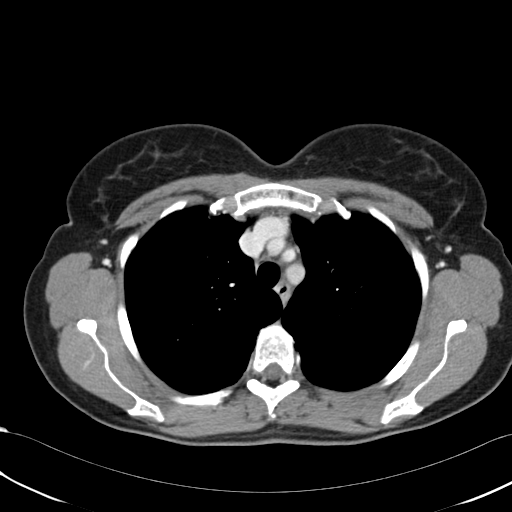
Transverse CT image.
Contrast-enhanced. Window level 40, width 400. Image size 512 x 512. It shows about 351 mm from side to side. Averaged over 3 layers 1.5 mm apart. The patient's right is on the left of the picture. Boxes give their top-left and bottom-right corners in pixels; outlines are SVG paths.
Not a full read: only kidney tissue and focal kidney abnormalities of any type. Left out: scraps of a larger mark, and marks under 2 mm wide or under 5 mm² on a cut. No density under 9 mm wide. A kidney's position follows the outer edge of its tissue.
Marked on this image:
This slice is roughly 18 cm above the level of the kidneys and shows no kidney.